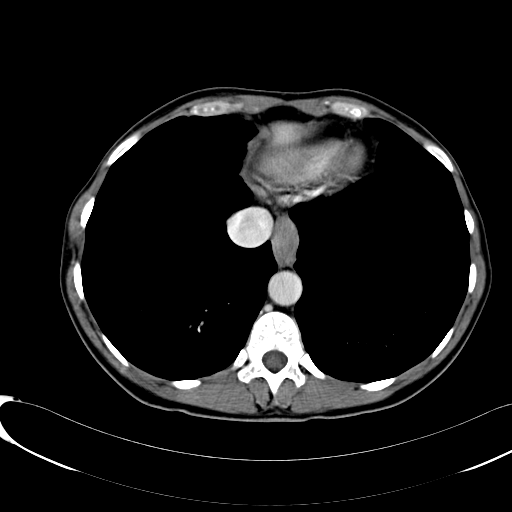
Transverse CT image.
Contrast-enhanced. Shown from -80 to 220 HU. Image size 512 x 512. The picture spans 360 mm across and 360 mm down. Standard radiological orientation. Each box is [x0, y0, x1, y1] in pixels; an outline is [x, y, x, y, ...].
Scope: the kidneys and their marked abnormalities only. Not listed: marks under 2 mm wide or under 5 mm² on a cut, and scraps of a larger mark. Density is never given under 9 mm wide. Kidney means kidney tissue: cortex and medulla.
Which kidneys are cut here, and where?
The slice lies above the level of the kidneys, by less than 3 cm; no kidney tissue is cut.
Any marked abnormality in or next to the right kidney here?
No.
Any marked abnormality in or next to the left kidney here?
No.